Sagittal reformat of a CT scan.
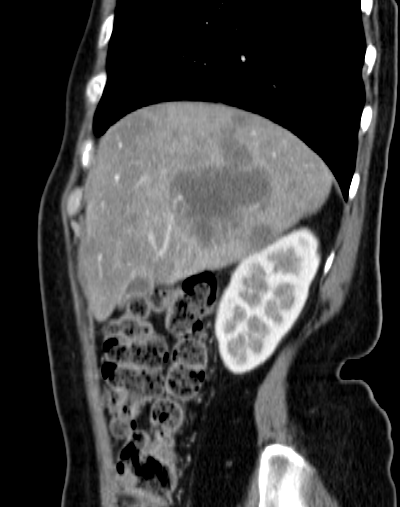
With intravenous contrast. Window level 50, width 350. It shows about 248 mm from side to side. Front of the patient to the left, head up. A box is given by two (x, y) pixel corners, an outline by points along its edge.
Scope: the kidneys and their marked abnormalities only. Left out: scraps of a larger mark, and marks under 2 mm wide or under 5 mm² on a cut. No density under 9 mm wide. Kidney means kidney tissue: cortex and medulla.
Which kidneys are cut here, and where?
Right kidney tissue: (213, 226)-(322, 376).
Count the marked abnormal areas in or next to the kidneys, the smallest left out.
None.
No focal abnormality is recorded in the right kidney on this cut.